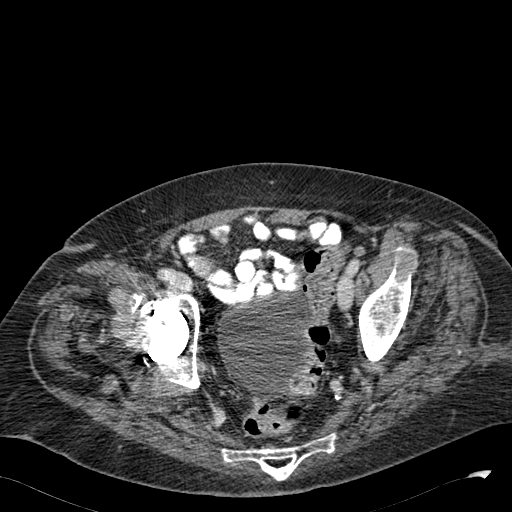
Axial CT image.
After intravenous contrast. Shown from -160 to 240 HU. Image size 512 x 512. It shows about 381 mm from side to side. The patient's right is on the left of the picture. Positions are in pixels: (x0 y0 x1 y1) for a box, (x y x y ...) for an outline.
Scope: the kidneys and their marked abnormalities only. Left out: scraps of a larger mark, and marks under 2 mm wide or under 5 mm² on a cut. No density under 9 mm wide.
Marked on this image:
No kidney is on this slice, which lies roughly 11 cm below the level of the kidneys.